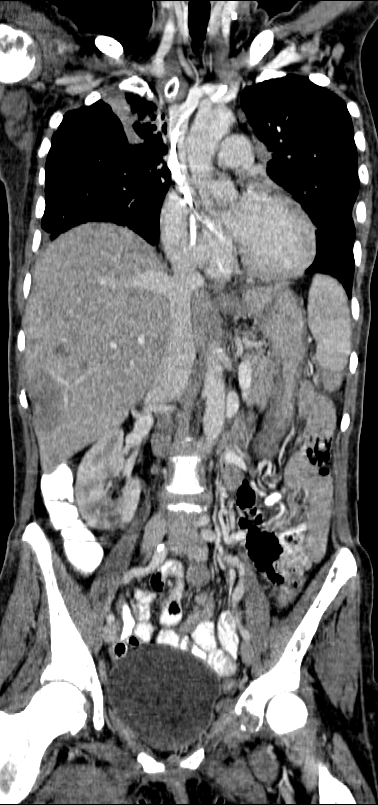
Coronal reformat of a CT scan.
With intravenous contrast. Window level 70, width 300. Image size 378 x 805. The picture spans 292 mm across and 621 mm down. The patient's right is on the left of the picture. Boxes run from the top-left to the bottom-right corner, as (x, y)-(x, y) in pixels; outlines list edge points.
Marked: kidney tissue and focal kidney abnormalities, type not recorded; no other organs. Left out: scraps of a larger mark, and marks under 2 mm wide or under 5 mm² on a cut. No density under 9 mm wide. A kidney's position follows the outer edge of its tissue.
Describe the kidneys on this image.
Right kidney (73, 426)-(142, 531). No left kidney on this image.
- Abnormality of the right kidney, lower pole, 9 x 6 mm, at (108, 514)-(122, 524).